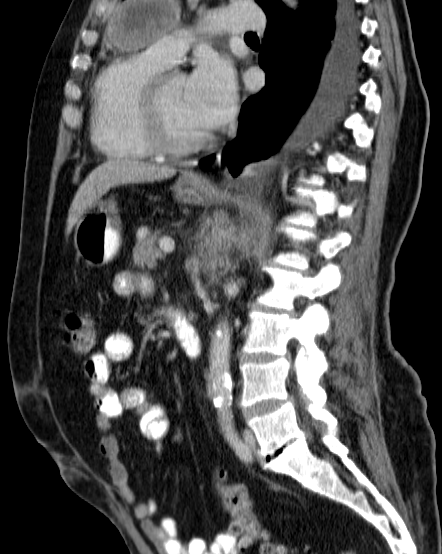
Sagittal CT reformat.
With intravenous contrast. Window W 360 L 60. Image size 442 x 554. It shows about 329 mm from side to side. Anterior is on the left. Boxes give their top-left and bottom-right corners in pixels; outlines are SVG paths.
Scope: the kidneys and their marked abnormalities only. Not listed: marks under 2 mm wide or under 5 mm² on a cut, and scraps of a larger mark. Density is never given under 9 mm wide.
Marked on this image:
No left kidney tissue is outlined on this cut, only the mass.
Mass next to the left kidney, at x1=225 y1=230 x2=243 y2=245; only its edge is cut here; more likely adrenal than renal.